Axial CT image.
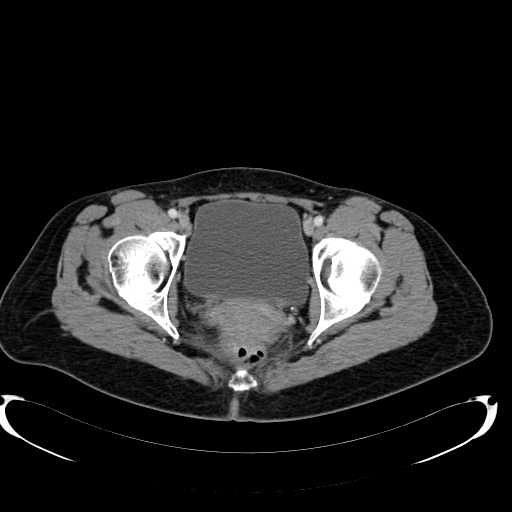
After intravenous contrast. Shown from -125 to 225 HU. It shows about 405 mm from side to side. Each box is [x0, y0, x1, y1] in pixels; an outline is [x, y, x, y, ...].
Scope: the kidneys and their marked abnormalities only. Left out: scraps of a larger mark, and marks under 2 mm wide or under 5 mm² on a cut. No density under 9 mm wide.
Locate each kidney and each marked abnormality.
The slice lies below the level of the kidney, by roughly 17 cm; no kidney tissue is cut.